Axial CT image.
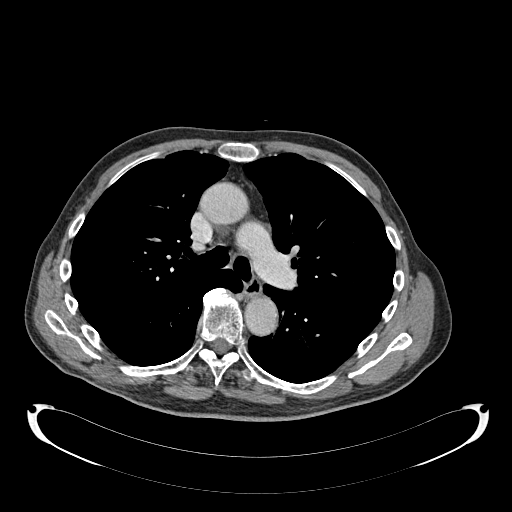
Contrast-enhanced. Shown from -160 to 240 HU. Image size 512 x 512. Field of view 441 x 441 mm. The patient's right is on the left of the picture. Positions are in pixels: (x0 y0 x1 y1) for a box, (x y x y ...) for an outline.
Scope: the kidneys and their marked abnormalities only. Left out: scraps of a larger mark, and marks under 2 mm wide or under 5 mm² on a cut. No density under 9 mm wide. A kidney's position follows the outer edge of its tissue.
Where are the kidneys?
The slice lies above the level of the kidneys, by about 15 cm; no kidney tissue is cut.
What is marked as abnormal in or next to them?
None.